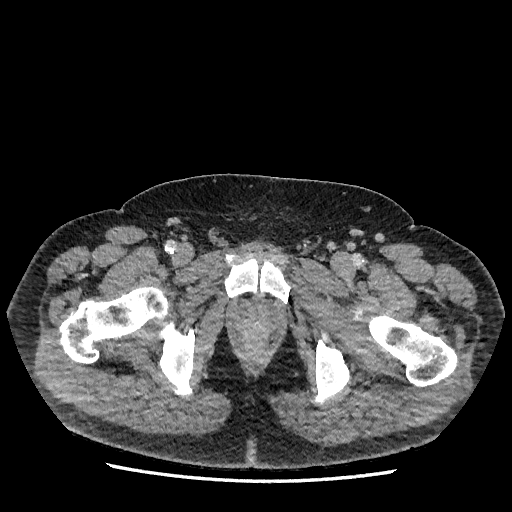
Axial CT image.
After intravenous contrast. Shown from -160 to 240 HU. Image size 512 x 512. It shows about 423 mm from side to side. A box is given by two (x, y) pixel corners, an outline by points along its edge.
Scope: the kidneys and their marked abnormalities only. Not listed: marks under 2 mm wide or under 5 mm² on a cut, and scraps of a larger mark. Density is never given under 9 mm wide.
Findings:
The slice lies below the level of the kidneys, by roughly 17 cm; no kidney tissue is cut.